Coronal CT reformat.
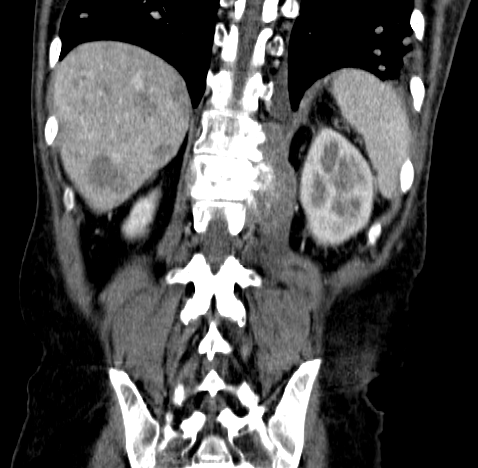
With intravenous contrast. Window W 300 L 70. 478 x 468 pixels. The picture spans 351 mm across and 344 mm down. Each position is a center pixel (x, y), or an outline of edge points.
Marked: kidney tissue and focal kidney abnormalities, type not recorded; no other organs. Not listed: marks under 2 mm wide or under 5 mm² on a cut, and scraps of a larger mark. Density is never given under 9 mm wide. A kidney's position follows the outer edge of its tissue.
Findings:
Right kidney tissue: outline (146, 197) (156, 197) (157, 201) (157, 205) (153, 210) (154, 214) (149, 220) (150, 224) (148, 224) (145, 227) (144, 231) (139, 235) (137, 235) (135, 237) (127, 237) (124, 233) (124, 227) (126, 221) (132, 213) (131, 210) (137, 202). Left kidney tissue: outline (325, 127) (336, 133) (339, 133) (353, 145) (355, 145) (365, 158) (365, 161) (372, 172) (372, 206) (370, 210) (370, 215) (362, 228) (354, 232) (347, 238) (340, 240) (340, 242) (325, 242) (325, 240) (321, 239) (312, 232) (313, 228) (307, 218) (307, 214) (302, 200) (301, 184) (304, 177) (302, 171) (309, 158) (309, 153) (313, 147) (313, 140).
No focal abnormality is marked in either kidney on this image.